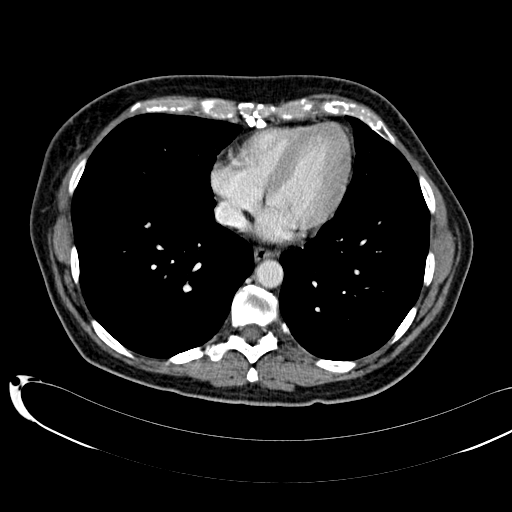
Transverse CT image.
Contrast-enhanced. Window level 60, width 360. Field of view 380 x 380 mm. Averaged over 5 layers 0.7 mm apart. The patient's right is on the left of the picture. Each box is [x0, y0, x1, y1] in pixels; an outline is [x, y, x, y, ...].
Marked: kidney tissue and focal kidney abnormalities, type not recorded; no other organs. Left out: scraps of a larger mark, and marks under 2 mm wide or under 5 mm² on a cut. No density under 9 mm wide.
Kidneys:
The slice lies above the level of the kidneys, by about 7 cm; no kidney tissue is cut.